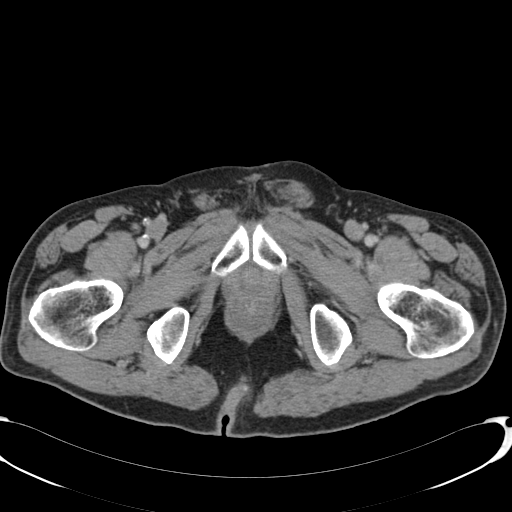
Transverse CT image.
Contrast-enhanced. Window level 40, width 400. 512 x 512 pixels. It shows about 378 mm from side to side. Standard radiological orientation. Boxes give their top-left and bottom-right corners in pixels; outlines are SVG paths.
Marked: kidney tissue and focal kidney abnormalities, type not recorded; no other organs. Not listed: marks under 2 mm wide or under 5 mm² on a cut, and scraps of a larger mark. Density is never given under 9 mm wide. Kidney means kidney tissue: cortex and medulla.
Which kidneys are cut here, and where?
This slice is about 18 cm below the level of the kidneys and shows no kidney.
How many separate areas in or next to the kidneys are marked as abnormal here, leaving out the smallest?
None.